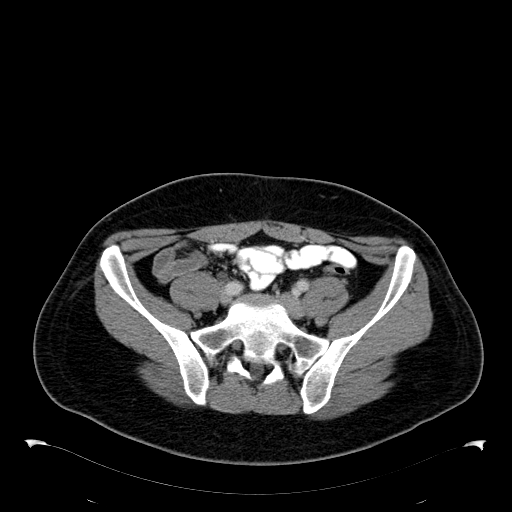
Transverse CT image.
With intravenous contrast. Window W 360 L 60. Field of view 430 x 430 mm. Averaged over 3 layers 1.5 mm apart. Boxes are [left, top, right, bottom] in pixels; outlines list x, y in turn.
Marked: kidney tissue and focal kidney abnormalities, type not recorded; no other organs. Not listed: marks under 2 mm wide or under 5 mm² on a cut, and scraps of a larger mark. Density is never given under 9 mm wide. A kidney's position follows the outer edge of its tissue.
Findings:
The slice lies below the level of the kidneys, by roughly 10 cm; no kidney tissue is cut.